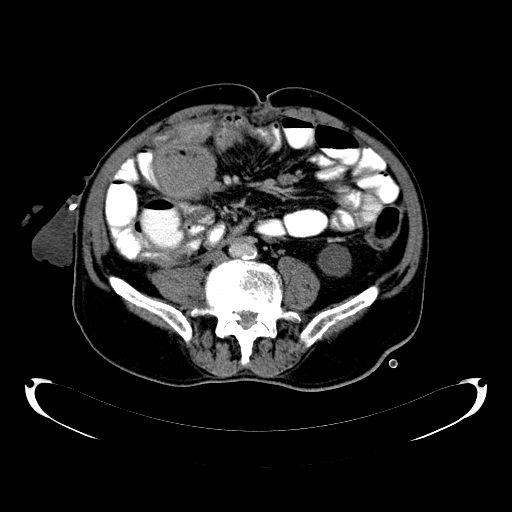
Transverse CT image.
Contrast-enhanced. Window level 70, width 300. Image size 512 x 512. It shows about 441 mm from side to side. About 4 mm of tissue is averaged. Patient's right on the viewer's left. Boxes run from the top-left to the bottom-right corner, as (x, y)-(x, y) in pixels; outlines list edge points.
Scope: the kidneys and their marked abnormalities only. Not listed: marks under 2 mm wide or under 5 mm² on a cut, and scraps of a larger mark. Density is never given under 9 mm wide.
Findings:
No right kidney on this image. On the left, this cut meets only the lesion; it joins the kidney tissue on other slices.
The left kidney has a lesion of 30 by 27 mm, at (317, 244)-(353, 278); average density 20 HU, near water density.